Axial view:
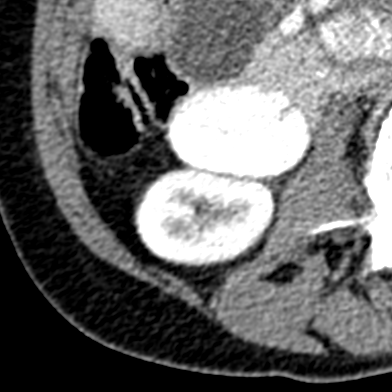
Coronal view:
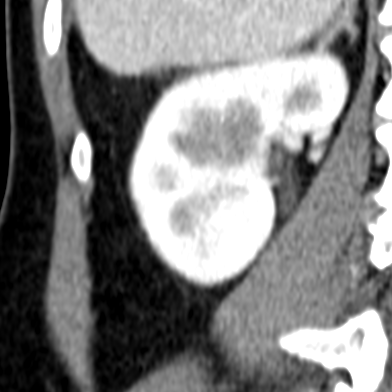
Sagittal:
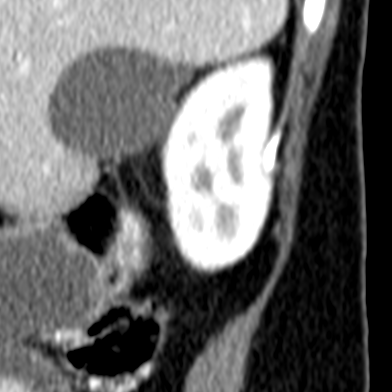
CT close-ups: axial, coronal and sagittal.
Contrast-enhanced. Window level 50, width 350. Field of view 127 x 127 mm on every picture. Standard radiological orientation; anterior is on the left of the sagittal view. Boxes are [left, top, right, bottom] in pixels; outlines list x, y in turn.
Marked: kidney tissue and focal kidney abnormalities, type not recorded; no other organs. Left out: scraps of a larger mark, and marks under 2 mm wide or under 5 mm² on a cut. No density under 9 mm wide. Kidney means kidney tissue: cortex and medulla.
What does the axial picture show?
Right kidney tissue: outline [174, 173, 201, 173, 216, 177, 238, 177, 248, 181, 256, 181, 258, 187, 266, 187, 269, 190, 269, 194, 273, 196, 273, 217, 269, 219, 269, 223, 263, 227, 260, 236, 258, 236, 248, 248, 239, 251, 236, 256, 231, 257, 228, 261, 206, 261, 204, 263, 194, 263, 192, 261, 166, 261, 146, 244, 146, 240, 138, 228, 138, 207, 144, 195, 154, 187, 162, 177], cut through its lower pole.
The right kidney shows no marked abnormality here.
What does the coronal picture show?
Right kidney tissue: outline [308, 52, 324, 54, 345, 74, 347, 82, 345, 105, 338, 110, 330, 126, 288, 126, 284, 127, 277, 137, 271, 137, 269, 139, 272, 142, 272, 154, 265, 172, 269, 191, 274, 197, 276, 206, 272, 216, 270, 231, 258, 249, 254, 259, 240, 273, 225, 281, 211, 285, 195, 282, 177, 271, 165, 258, 146, 231, 144, 222, 139, 217, 133, 201, 134, 160, 142, 148, 146, 132, 164, 100, 177, 86, 193, 76, 216, 70, 239, 72].
No focal abnormality is marked in the right kidney on this image.
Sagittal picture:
Right kidney tissue: outline [252, 58, 268, 61, 274, 68, 269, 91, 269, 110, 266, 121, 269, 194, 262, 227, 254, 245, 233, 264, 201, 266, 190, 260, 181, 248, 175, 234, 174, 221, 168, 201, 165, 152, 177, 118, 207, 77, 221, 67].
No focal abnormality is marked in the right kidney on this image.